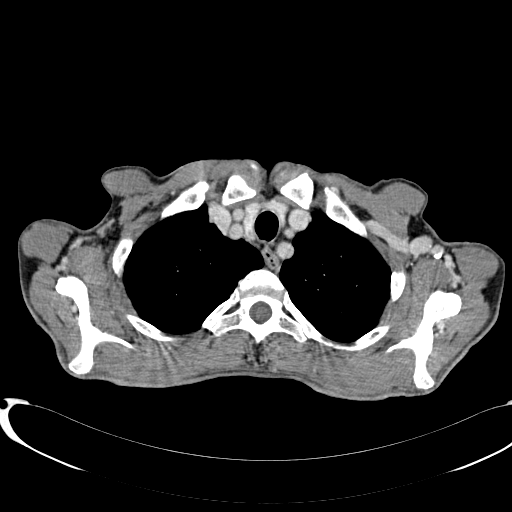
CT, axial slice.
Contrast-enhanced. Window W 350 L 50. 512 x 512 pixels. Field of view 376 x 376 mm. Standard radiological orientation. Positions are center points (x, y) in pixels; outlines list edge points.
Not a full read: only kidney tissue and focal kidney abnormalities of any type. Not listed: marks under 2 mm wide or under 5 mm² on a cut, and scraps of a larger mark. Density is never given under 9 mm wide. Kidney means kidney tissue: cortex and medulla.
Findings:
The slice lies above the level of the kidneys, by about 23 cm; no kidney tissue is cut.